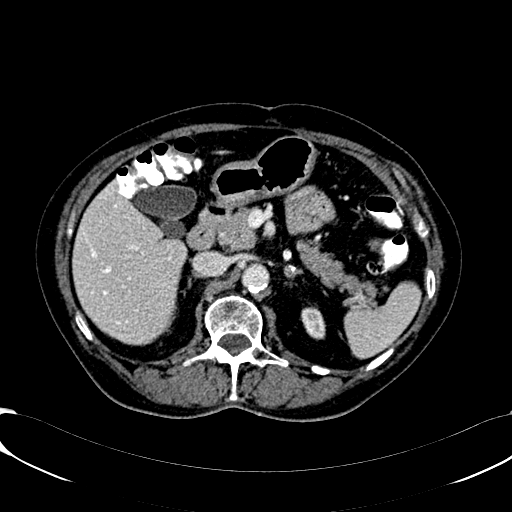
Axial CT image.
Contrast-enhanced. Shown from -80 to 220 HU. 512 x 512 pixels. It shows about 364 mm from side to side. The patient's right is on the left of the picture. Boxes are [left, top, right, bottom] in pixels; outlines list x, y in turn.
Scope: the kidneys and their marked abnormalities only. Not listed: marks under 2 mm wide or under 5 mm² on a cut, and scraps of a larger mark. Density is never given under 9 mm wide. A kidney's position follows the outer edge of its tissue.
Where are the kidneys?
This cut lies at the very end of the right kidney. Left kidney [300, 306, 327, 342], at the level of its upper pole.
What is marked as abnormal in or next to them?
No focal abnormality is recorded in the left kidney on this cut.